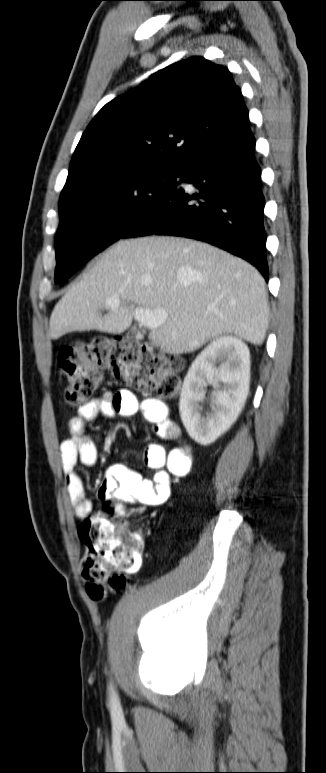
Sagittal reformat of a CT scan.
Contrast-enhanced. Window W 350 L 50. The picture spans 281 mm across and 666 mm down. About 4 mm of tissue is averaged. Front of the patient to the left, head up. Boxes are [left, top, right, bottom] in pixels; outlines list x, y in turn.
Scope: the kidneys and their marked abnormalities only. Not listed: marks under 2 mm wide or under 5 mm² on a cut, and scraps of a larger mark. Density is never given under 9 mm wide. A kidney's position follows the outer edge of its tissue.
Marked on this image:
Right kidney tissue: [178, 334, 253, 449].
No focal abnormality is marked in the right kidney on this image.